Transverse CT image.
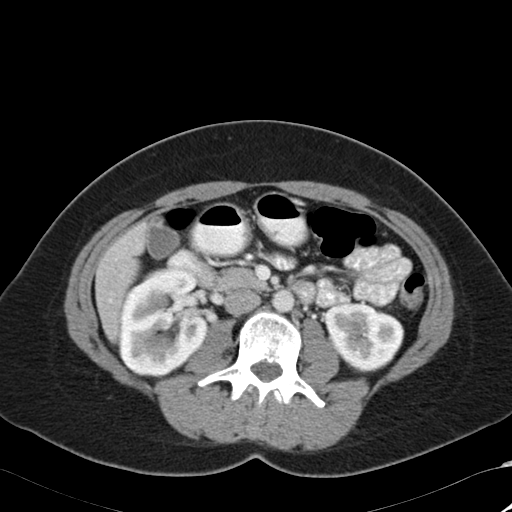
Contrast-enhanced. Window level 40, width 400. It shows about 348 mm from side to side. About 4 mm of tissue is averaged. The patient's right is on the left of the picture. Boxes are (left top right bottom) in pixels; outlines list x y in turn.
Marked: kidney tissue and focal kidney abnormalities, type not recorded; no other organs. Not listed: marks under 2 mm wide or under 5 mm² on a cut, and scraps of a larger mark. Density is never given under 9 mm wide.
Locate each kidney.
The right renal parenchyma is at (117 268 209 378), cut through its middle third. Left kidney (322 301 406 373), cut through its lower third.
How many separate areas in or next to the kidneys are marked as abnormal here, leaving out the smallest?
None.
No focal abnormality is recorded in either kidney on this cut.